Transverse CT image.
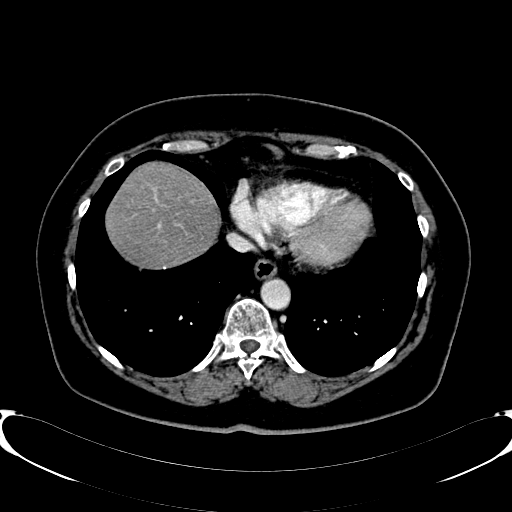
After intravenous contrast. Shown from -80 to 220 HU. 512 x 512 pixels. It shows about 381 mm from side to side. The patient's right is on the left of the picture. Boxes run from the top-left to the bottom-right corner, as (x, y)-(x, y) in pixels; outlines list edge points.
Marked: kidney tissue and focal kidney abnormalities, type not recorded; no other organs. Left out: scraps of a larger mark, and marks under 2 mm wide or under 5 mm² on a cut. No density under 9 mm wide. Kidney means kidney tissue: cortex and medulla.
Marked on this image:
This slice is about 7 cm above the level of the kidneys and shows no kidney.